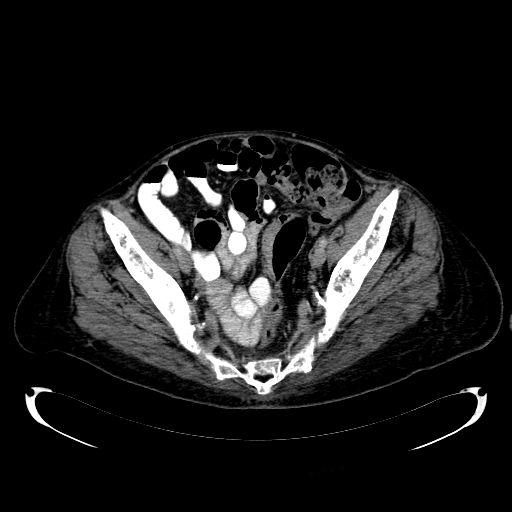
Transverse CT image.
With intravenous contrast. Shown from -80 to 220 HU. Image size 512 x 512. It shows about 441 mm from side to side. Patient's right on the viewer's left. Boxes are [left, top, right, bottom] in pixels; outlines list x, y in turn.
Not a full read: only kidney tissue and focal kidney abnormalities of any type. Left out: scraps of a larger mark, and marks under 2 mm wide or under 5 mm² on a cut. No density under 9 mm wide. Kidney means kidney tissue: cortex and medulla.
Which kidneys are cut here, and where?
No kidney is on this slice, which lies about 6 cm below the level of the kidneys.
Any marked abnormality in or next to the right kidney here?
No.
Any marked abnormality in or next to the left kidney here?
No.